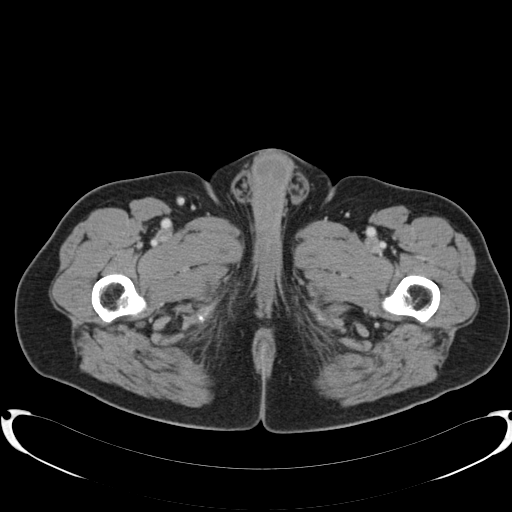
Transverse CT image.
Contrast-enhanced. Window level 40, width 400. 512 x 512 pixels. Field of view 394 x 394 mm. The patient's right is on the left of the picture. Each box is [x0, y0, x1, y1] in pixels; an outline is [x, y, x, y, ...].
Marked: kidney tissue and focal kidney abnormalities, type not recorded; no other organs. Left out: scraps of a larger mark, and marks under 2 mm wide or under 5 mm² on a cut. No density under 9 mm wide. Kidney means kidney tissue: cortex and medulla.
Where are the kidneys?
This slice is about 25 cm below the level of the kidneys and shows no kidney.
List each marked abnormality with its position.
None.